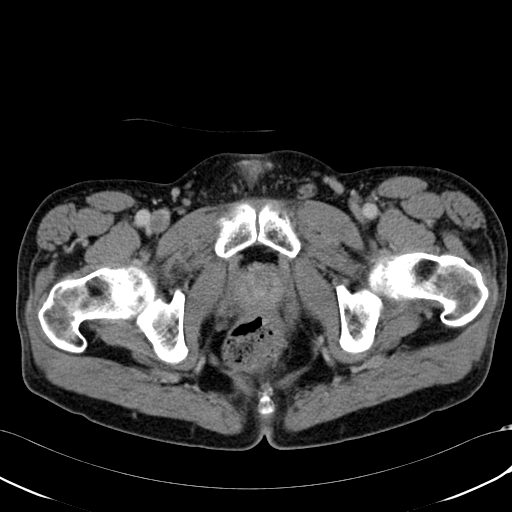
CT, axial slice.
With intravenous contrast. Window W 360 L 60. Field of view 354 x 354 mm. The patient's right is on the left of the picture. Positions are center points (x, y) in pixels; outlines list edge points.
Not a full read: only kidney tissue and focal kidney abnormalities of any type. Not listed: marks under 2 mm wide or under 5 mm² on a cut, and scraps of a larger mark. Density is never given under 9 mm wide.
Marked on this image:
The slice lies below the level of the kidneys, by roughly 19 cm; no kidney tissue is cut.